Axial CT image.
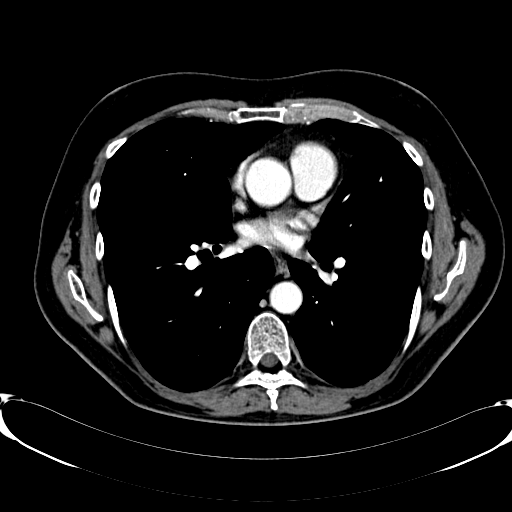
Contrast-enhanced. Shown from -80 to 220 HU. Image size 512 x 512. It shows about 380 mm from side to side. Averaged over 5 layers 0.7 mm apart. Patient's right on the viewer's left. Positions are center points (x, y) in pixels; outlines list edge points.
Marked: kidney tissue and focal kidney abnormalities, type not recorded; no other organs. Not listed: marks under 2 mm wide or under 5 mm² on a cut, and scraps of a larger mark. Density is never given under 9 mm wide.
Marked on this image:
No kidney is on this slice, which lies about 16 cm above the level of the kidneys.